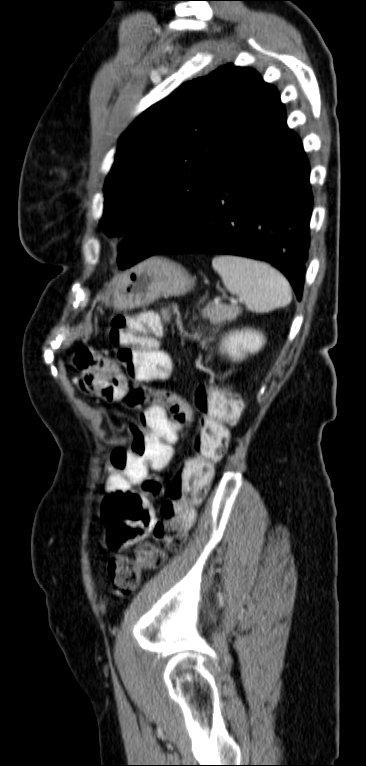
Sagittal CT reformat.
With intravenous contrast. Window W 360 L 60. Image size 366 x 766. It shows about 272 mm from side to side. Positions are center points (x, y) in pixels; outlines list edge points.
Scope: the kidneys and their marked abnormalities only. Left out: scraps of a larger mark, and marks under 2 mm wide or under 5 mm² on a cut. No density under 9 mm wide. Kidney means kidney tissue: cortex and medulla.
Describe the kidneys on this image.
Left kidney tissue: outline (245, 330) (258, 331) (261, 333) (266, 342) (258, 351) (247, 353) (245, 355) (245, 358) (238, 362) (234, 359) (231, 359) (223, 353) (221, 343) (223, 338) (228, 333).
The left kidney shows no marked focal lesion here.